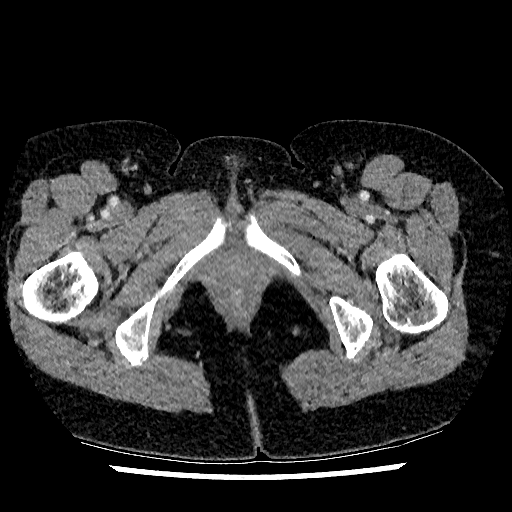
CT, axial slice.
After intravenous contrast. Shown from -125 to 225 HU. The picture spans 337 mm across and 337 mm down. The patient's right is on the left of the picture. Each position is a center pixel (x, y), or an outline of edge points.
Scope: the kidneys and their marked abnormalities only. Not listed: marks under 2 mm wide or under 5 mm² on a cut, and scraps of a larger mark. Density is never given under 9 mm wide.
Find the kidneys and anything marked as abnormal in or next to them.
No kidney is on this slice, which lies roughly 22 cm below the level of the kidneys.